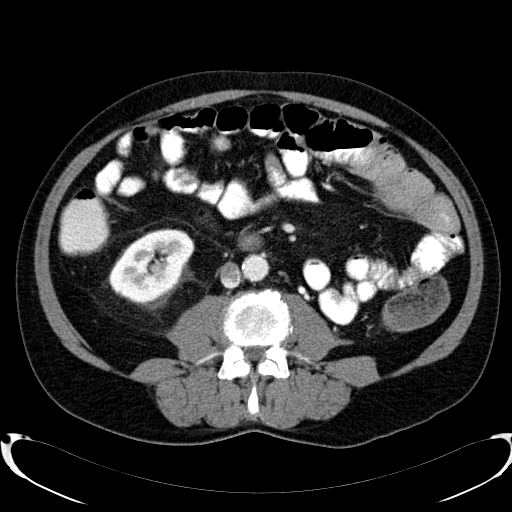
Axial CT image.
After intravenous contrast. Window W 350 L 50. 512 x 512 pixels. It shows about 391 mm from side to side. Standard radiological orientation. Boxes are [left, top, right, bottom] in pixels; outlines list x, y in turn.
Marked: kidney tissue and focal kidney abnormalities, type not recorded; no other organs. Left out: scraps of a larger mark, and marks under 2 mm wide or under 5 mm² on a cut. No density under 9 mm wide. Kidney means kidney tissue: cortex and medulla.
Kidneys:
Right kidney [108, 227, 196, 306], cut through its lower pole. The left renal fossa holds no kidney.